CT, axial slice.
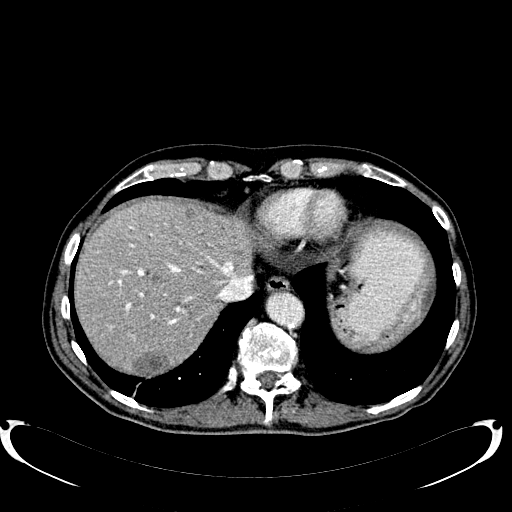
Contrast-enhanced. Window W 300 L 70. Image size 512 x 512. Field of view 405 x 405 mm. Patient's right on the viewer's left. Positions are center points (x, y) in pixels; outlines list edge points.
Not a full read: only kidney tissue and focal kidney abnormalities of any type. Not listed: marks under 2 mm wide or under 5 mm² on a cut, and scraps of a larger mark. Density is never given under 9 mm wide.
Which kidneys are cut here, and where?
This slice is roughly 7 cm above the level of the kidney and shows no kidney.
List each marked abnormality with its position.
None.